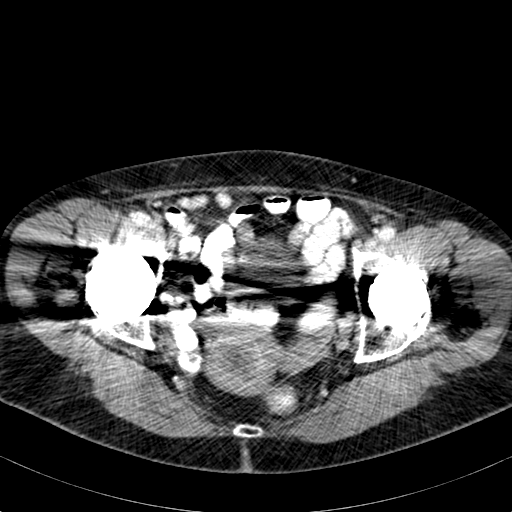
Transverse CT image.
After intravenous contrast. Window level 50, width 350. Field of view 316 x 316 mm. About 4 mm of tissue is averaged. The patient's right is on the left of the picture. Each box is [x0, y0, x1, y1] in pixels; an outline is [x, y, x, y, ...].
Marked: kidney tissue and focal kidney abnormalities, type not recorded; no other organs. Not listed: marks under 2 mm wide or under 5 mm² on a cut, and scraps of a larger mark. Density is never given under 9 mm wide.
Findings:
The slice lies below the level of the kidneys, by roughly 15 cm; no kidney tissue is cut.